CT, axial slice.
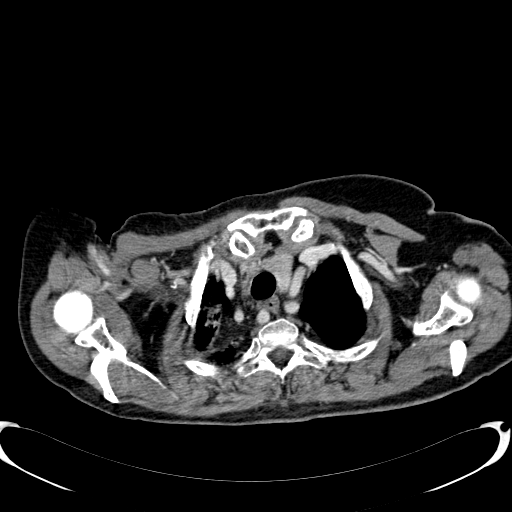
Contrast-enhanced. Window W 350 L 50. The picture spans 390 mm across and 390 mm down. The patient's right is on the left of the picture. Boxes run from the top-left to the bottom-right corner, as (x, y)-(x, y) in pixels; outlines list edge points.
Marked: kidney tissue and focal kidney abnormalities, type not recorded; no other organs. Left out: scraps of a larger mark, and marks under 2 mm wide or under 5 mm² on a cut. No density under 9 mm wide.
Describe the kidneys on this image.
No kidney is on this slice, which lies roughly 25 cm above the level of the kidney.